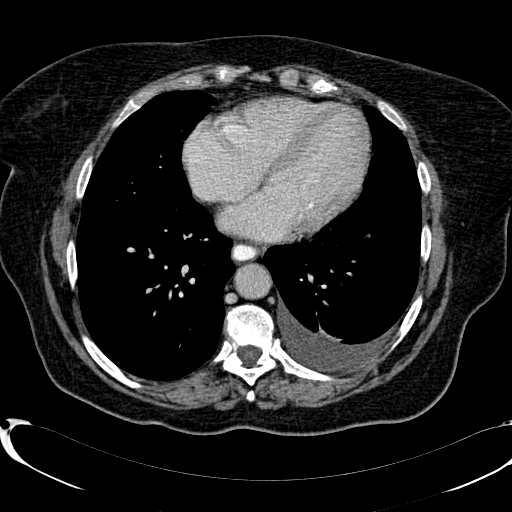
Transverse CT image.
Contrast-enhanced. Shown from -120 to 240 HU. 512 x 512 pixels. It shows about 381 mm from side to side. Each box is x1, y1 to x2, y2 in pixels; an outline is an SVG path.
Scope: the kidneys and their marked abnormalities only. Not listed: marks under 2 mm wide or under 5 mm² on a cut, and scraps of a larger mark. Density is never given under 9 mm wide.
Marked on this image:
This slice is about 7 cm above the level of the kidneys and shows no kidney.